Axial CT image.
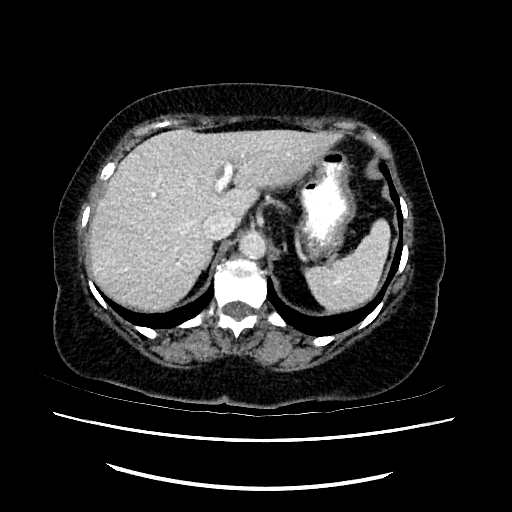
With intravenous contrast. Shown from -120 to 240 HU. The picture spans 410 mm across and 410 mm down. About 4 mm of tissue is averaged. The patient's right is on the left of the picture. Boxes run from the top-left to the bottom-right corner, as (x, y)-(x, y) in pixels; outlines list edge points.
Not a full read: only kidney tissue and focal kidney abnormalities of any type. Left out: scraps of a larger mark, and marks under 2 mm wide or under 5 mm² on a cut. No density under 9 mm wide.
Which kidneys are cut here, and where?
The slice lies above the level of the kidneys, by less than 3 cm; no kidney tissue is cut.
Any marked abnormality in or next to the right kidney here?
No.
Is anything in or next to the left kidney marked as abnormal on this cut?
No.